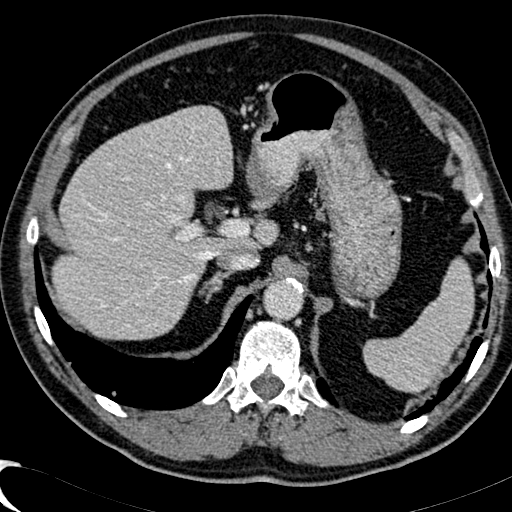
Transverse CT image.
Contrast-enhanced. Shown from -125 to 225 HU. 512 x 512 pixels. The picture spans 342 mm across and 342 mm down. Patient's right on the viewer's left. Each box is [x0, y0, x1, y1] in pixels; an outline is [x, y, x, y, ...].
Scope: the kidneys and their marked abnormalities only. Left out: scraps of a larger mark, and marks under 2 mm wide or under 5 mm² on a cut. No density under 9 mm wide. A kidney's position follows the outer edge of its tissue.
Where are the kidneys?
No kidney is on this slice, which lies less than 3 cm above the level of the kidneys.
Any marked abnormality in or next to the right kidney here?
No.
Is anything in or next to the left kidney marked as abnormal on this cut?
No.